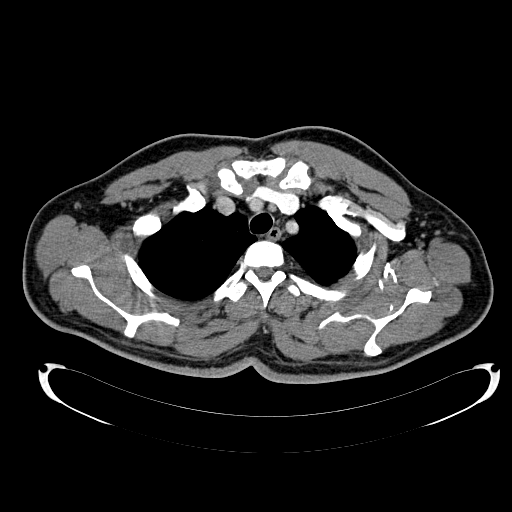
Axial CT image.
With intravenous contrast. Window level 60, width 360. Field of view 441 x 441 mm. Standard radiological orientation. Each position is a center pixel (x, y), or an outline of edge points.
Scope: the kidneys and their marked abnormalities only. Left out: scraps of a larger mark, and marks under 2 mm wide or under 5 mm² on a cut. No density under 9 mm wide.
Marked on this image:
This slice is about 21 cm above the level of the kidneys and shows no kidney.